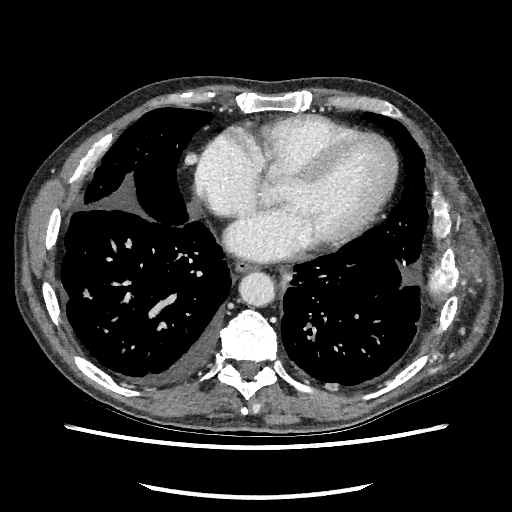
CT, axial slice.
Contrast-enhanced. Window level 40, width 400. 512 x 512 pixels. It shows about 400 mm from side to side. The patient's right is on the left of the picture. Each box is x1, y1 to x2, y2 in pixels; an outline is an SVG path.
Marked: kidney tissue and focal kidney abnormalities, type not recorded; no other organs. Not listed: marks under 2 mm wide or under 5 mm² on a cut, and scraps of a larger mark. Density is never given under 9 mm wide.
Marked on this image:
This slice is about 7 cm above the level of the kidneys and shows no kidney.